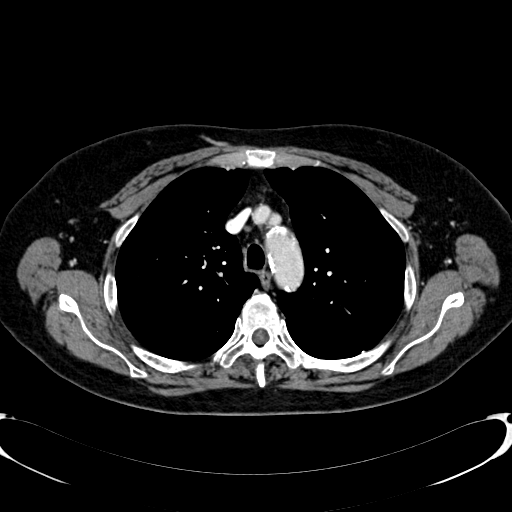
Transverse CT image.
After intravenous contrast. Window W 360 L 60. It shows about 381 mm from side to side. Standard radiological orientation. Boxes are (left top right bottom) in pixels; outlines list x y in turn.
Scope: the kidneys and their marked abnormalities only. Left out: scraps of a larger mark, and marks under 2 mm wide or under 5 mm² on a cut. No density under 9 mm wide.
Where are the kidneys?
This slice is about 19 cm above the level of the kidney and shows no kidney.
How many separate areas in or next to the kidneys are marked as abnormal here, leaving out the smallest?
None.